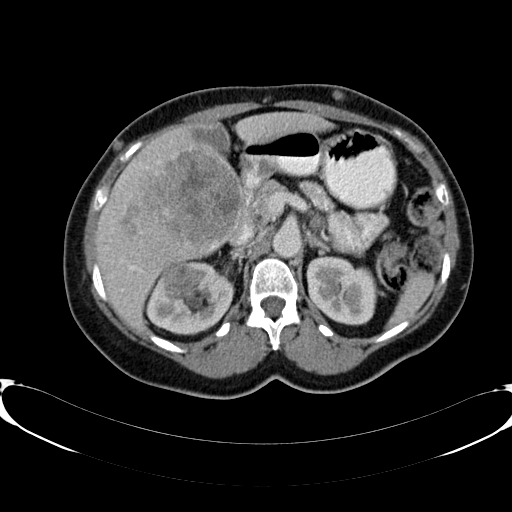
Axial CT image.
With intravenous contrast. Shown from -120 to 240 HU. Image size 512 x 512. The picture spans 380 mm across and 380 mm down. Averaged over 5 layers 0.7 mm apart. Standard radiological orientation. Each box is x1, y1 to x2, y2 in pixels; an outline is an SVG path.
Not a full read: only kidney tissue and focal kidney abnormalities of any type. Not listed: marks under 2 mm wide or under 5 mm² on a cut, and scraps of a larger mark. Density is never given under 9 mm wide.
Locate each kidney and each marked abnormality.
Right kidney tissue: outline M185 263L209 265L214 268L219 274L226 276L232 284V296L225 314L213 327L204 329L199 333L190 335L173 333V331H168L167 329L154 324L148 312L150 296L162 277L164 291L169 296L176 298H183L190 295L189 299L191 307L193 309H205L208 306L209 297L201 292L199 294L195 293L197 285L203 278V274L198 270L184 265Z. The left renal parenchyma is at x1=305 y1=255 x2=379 y2=327, at the level of its upper pole.
32 x 27 mm abnormality of the right kidney, anterior part, at x1=162 y1=263 x2=204 y2=299; attenuation near 60 HU, darker than the nearby kidney tissue (about 115 HU).
No focal abnormality is marked in the left kidney on this image.